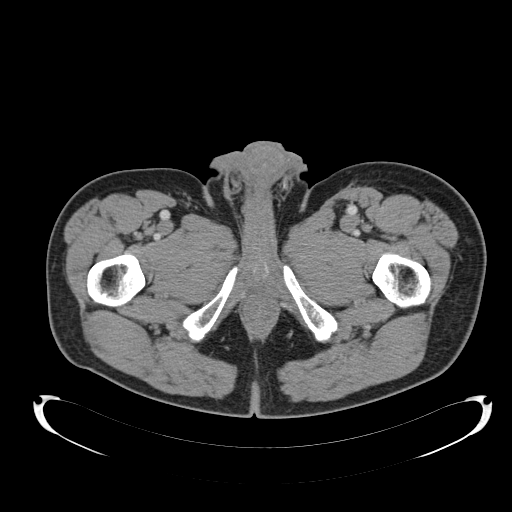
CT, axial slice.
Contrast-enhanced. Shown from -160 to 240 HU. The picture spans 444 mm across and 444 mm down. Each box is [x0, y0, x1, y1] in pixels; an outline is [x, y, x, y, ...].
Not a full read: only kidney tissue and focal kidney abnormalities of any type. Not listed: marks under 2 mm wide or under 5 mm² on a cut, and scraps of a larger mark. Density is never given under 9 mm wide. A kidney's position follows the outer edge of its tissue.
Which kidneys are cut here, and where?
This slice is about 23 cm below the level of the kidneys and shows no kidney.
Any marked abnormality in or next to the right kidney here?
No.
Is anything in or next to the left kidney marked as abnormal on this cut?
No.